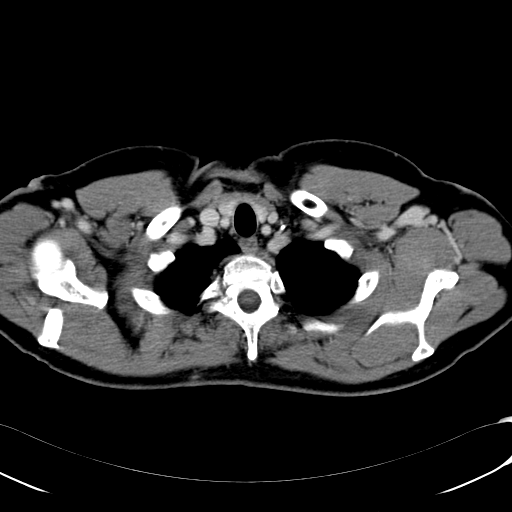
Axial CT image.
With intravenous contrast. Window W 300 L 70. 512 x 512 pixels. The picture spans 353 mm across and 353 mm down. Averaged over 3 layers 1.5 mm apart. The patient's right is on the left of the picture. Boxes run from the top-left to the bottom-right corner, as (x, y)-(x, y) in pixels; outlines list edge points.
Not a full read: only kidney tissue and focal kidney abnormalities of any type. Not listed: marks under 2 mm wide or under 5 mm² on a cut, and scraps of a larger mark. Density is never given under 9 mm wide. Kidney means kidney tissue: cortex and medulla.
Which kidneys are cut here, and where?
The slice lies above the level of the kidneys, by about 25 cm; no kidney tissue is cut.
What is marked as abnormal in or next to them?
None.